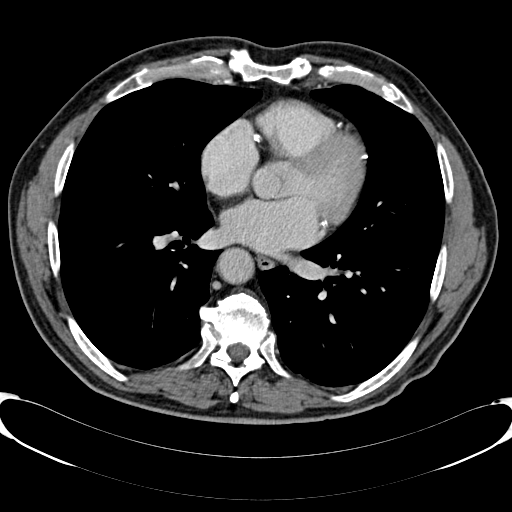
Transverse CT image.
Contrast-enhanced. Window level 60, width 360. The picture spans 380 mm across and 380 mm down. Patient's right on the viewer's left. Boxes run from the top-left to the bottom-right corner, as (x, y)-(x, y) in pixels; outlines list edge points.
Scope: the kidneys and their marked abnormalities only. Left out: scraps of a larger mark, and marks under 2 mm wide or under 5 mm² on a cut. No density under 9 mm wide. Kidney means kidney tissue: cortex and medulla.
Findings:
This slice is about 11 cm above the level of the kidneys and shows no kidney.